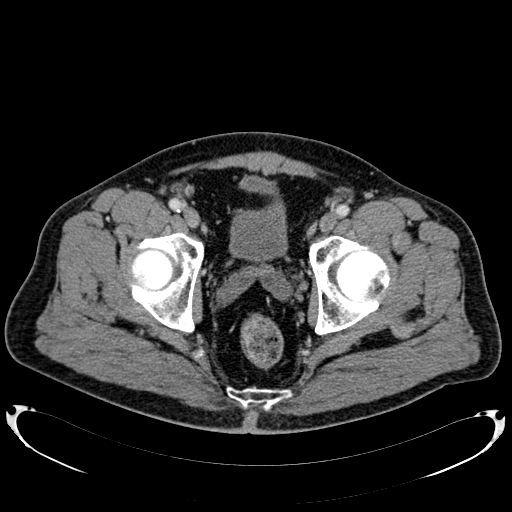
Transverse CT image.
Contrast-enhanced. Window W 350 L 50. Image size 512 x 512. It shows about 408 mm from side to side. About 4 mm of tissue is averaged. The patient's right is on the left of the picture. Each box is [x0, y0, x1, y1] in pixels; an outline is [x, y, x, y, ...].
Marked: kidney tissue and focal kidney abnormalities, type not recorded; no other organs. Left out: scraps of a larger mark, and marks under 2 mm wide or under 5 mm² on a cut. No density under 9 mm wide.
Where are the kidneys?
This slice is about 13 cm below the level of the kidneys and shows no kidney.
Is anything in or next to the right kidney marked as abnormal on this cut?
No.
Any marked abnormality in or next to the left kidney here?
No.